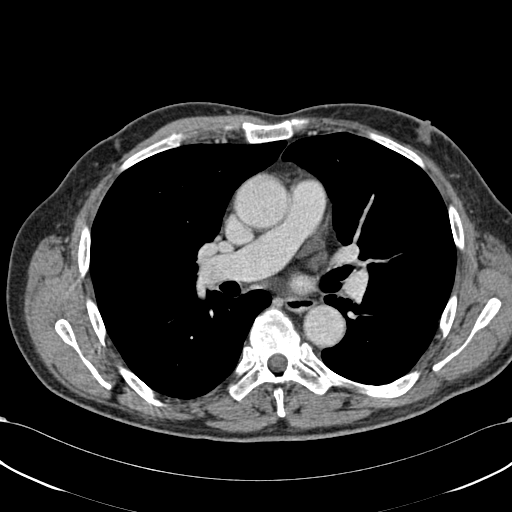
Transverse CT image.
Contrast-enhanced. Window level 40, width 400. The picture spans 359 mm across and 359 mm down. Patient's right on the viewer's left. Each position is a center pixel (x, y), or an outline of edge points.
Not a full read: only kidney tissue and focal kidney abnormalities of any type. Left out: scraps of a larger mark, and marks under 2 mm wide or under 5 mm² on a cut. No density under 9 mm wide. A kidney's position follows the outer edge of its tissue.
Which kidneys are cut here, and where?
The slice lies above the level of the kidneys, by about 16 cm; no kidney tissue is cut.
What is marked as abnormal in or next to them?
None.